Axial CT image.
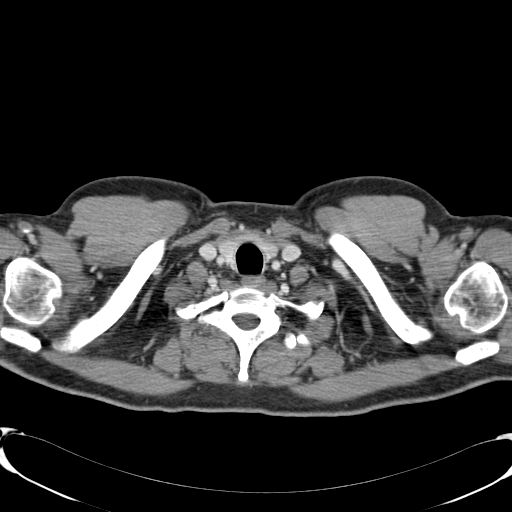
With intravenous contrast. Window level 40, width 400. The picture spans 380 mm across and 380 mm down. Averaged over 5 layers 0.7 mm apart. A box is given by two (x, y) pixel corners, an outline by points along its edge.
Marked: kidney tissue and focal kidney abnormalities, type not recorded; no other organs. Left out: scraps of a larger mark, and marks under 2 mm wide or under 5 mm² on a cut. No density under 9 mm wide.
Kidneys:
No kidney is on this slice, which lies about 26 cm above the level of the kidneys.